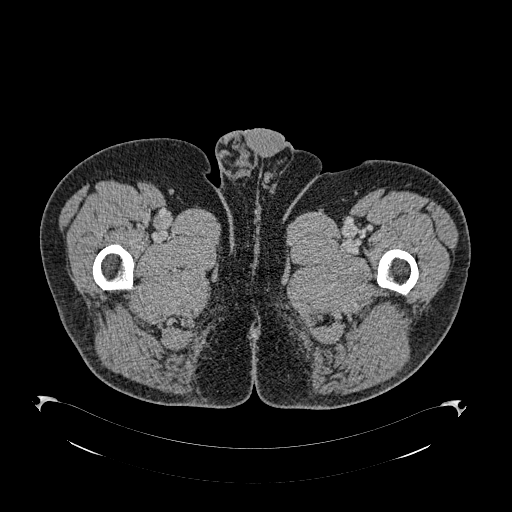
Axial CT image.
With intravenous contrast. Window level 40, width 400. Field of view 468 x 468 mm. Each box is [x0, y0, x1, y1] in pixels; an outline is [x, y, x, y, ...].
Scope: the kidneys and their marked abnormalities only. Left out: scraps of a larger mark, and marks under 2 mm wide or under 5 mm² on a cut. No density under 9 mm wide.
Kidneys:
No kidney is on this slice, which lies about 30 cm below the level of the kidneys.